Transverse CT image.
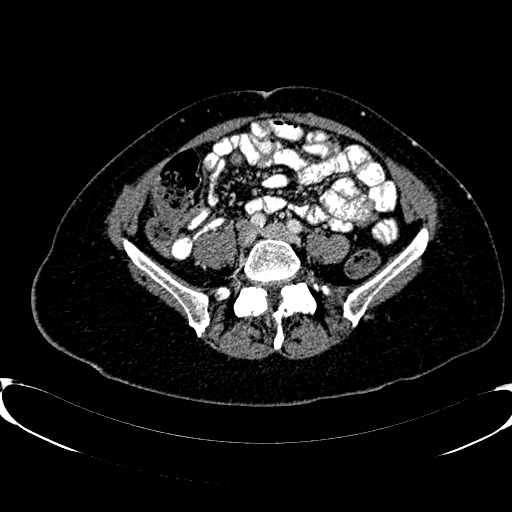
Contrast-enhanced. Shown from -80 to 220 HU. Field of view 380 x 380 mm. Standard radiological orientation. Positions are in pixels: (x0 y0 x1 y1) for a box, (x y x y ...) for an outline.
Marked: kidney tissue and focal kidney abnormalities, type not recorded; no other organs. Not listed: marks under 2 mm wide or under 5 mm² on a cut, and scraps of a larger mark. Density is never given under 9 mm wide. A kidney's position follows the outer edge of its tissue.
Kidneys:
This slice is about 5 cm below the level of the kidneys and shows no kidney.